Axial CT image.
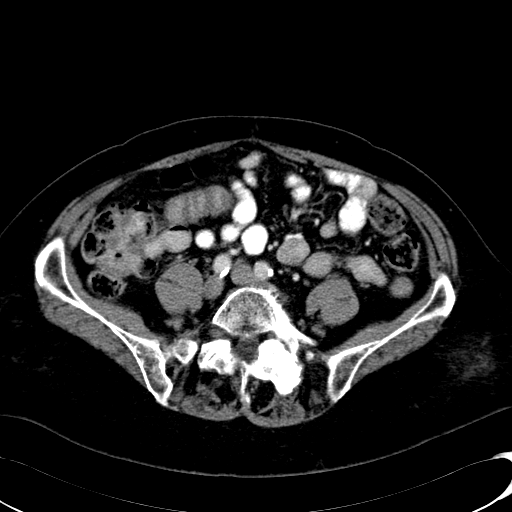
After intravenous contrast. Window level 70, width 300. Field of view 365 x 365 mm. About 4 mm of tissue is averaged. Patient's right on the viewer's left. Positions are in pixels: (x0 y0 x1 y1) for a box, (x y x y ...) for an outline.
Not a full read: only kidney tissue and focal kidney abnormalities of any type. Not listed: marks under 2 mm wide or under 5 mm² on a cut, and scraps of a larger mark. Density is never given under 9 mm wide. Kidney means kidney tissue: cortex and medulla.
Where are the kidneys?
This slice is about 3 cm below the level of the kidneys and shows no kidney.
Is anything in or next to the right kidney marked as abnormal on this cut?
No.
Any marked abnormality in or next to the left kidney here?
No.